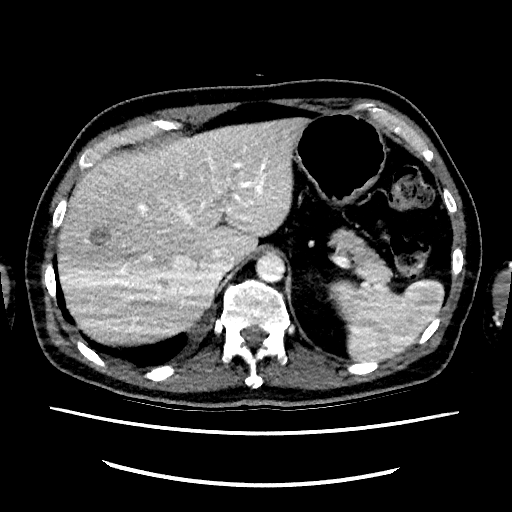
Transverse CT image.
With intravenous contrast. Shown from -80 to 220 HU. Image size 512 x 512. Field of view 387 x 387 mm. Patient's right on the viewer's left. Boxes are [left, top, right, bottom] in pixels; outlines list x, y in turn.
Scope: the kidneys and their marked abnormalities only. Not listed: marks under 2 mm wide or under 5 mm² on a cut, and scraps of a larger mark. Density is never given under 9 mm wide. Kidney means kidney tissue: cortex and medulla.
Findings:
No kidney is on this slice, which lies less than 3 cm above the level of the kidney.